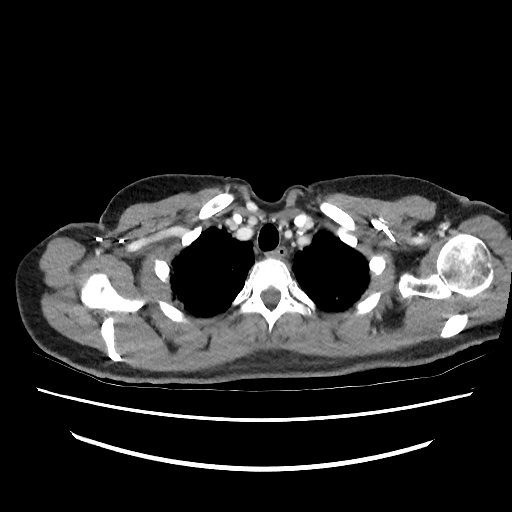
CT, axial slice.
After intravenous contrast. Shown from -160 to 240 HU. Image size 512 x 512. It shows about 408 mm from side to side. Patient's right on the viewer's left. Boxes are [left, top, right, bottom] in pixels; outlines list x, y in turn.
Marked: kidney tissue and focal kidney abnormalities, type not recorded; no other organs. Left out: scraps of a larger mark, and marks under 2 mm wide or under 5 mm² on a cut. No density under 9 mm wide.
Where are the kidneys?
No kidney is on this slice, which lies roughly 24 cm above the level of the kidneys.
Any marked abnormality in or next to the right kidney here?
No.
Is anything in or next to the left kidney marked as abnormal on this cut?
No.